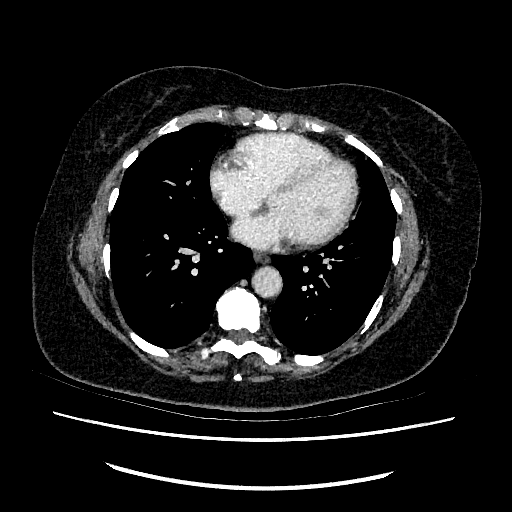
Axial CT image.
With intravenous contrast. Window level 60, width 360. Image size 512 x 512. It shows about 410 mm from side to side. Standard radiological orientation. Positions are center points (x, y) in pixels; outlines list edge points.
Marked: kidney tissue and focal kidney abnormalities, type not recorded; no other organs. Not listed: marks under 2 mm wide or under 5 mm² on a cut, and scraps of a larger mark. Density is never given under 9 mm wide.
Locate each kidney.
No kidney is on this slice, which lies roughly 9 cm above the level of the kidneys.
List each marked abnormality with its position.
None.